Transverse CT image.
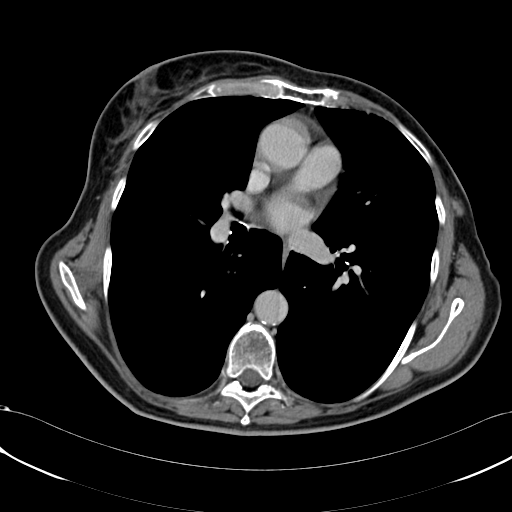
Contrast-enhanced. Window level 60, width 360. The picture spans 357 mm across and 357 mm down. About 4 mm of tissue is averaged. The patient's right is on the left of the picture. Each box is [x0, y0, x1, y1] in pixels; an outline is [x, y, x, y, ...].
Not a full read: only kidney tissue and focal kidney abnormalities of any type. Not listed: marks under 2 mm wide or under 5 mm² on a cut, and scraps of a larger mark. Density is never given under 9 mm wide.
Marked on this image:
No kidney is on this slice, which lies roughly 16 cm above the level of the kidneys.